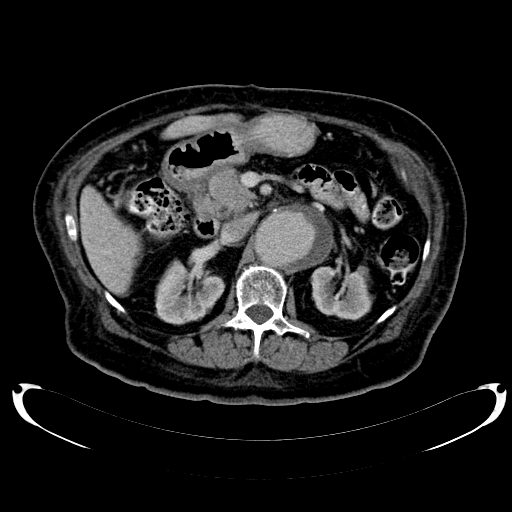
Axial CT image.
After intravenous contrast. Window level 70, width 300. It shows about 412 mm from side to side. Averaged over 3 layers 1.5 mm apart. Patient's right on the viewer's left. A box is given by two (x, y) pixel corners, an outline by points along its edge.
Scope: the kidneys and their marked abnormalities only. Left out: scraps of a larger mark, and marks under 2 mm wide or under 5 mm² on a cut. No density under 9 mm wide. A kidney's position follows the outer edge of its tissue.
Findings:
Right kidney tissue: outline (174, 260) (179, 261) (188, 273) (184, 287) (184, 291) (188, 294) (193, 294) (198, 289) (201, 280) (206, 276) (216, 276) (220, 278) (224, 283) (224, 291) (220, 298) (217, 300) (213, 307) (209, 308) (206, 311) (204, 317) (180, 325) (171, 324) (160, 318) (158, 315) (156, 304) (156, 292) (158, 285) (168, 266). Left kidney tissue: outline (319, 267) (331, 267) (335, 270) (336, 278) (335, 277) (333, 281) (333, 292) (338, 299) (341, 299) (348, 289) (348, 288) (343, 284) (345, 275) (347, 273) (351, 273) (358, 270) (362, 275) (367, 274) (368, 292) (369, 296) (372, 298) (372, 307) (370, 308) (369, 312) (359, 319) (344, 319) (333, 316) (332, 314) (324, 314) (319, 311) (312, 297) (312, 275) (313, 272).
0.6 x 0.4 cm lesion of the right kidney, posteromedial part, at (205, 307)-(213, 315). Left renal lesion, at (308, 276)-(314, 284); under 5 mm on this cut. The left kidney has a lesion of 0.9 x 0.7 cm, anterolateral part, at (357, 265)-(370, 276).